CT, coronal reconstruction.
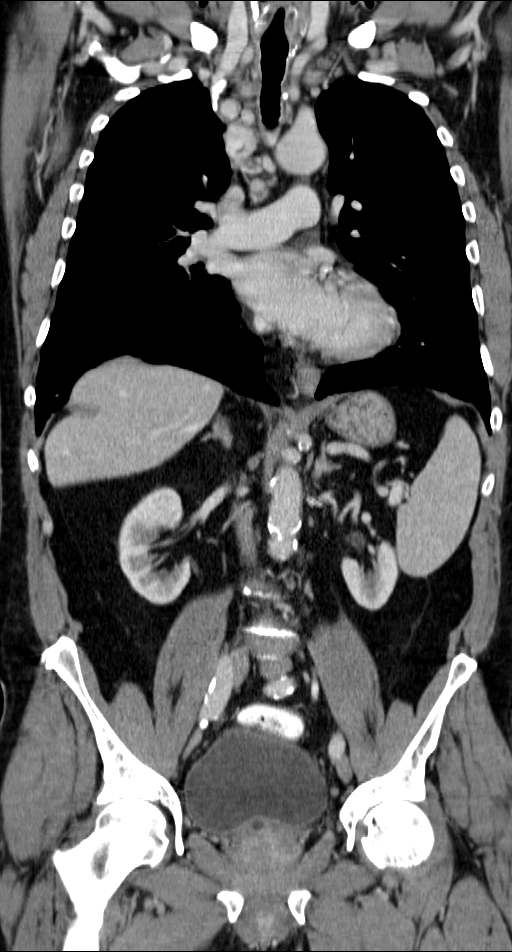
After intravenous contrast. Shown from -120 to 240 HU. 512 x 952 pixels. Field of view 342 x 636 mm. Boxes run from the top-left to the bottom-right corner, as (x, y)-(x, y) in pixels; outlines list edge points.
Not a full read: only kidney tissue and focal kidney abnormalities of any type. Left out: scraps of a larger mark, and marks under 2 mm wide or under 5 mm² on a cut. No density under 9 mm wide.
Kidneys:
Right kidney tissue: outline (162, 487) (172, 488) (178, 493) (181, 501) (182, 514) (179, 525) (175, 529) (169, 529) (162, 532) (154, 542) (151, 549) (154, 569) (159, 573) (164, 571) (168, 573) (171, 572) (177, 565) (181, 564) (185, 559) (189, 559) (191, 575) (180, 595) (175, 600) (169, 604) (152, 604) (134, 589) (123, 572) (120, 564) (119, 538) (123, 523) (132, 509) (149, 493). Left kidney tissue: outline (382, 542) (386, 542) (395, 554) (398, 565) (398, 578) (394, 590) (382, 608) (376, 611) (370, 611) (362, 608) (350, 593) (349, 588) (343, 577) (341, 564) (344, 559) (349, 557) (358, 563) (365, 573) (371, 573) (373, 571) (375, 559).
No lesion is recorded in the right kidney on this cut.